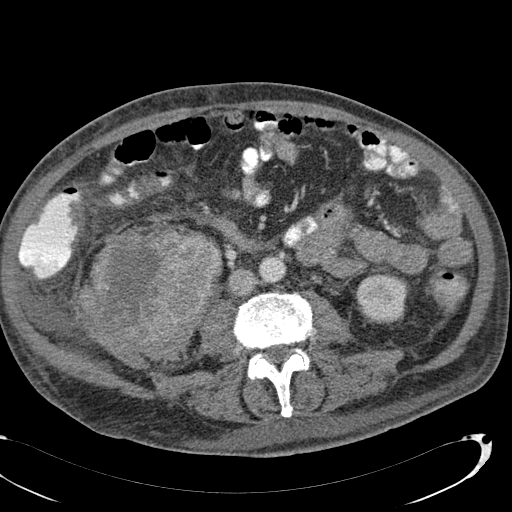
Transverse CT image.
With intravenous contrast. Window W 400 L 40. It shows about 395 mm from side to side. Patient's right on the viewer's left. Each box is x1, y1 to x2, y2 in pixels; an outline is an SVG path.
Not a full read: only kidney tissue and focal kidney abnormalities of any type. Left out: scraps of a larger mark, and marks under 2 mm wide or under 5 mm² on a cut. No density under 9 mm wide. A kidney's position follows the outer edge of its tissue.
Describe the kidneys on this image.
On the right, this cut meets only the lesion; it joins the kidney tissue on other slices. Left kidney x1=354 y1=274 x2=409 y2=325, at the level of its lower pole.
12.5 x 11.5 cm lesion of the right kidney, outline M158 224L167 225L176 229L189 228L205 237L214 238L215 244L217 248L220 250L222 262V273L218 282L221 286V296L211 311L205 315V319L202 326L194 331L189 337L185 347L189 354V358L186 362L155 363L151 360L149 363V367L147 369H137L129 364L114 358L107 351L101 348L90 335H87L81 331L76 324L75 319V294L81 285L88 284L90 277V269L94 261V256L96 252L101 249L104 245V237L106 235L116 236L128 229H145Z; average density 45 HU.
No lesion is recorded in the left kidney on this cut.